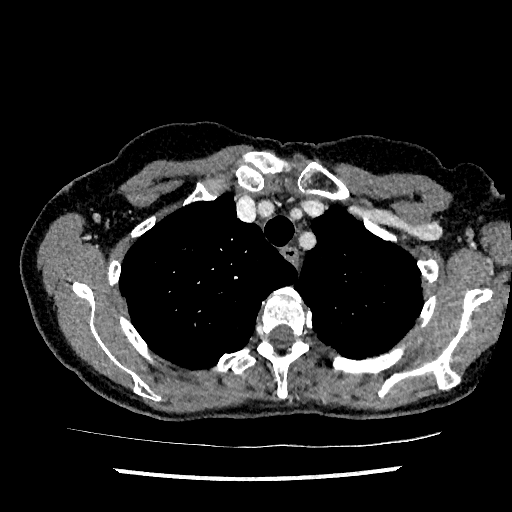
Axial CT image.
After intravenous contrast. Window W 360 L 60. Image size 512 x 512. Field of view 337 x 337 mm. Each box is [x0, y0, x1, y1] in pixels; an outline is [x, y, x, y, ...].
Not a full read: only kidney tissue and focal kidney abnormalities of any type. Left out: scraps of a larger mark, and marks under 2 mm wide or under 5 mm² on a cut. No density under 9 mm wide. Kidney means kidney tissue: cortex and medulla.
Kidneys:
This slice is roughly 23 cm above the level of the kidneys and shows no kidney.